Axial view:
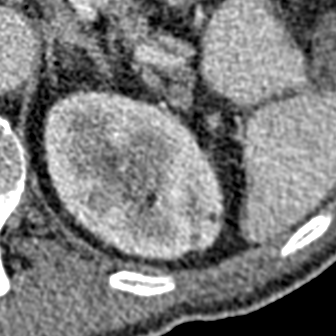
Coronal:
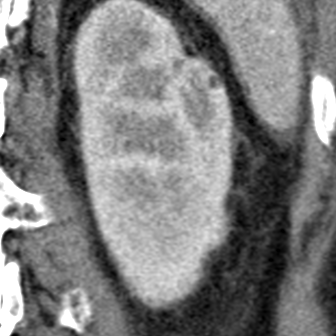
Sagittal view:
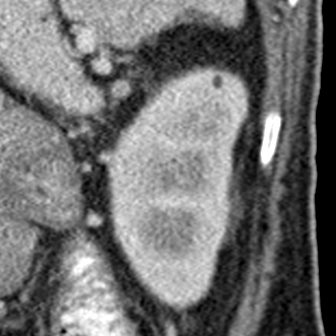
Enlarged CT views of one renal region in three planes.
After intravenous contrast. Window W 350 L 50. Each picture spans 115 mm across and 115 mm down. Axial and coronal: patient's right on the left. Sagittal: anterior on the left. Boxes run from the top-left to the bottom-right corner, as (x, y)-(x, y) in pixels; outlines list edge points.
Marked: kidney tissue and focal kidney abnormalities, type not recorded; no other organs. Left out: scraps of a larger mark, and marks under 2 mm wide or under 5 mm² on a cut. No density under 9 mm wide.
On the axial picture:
Left kidney tissue: (44, 87)-(224, 260), cut through its upper pole.
Left renal focal lesion, at (186, 231)-(203, 247); smaller than 5 mm in this plane. Left renal focal lesion, at (206, 210)-(218, 224); smaller than 5 mm in this plane.
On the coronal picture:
Left kidney (70, 0)-(236, 310).
Focal lesion of the left kidney, at (206, 73)-(223, 90); under 5 mm on this cut.
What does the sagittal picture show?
Left kidney (106, 68)-(253, 310).
Left renal focal lesion, at (210, 73)-(225, 90); under 5 mm on this cut.
The focal lesion at (206, 210)-(218, 224) (axial), (206, 73)-(223, 90) (coronal) and (210, 73)-(225, 90) (sagittal) is one and the same: left kidney, posterolateral part, at the junction of the mid portion and upper pole.